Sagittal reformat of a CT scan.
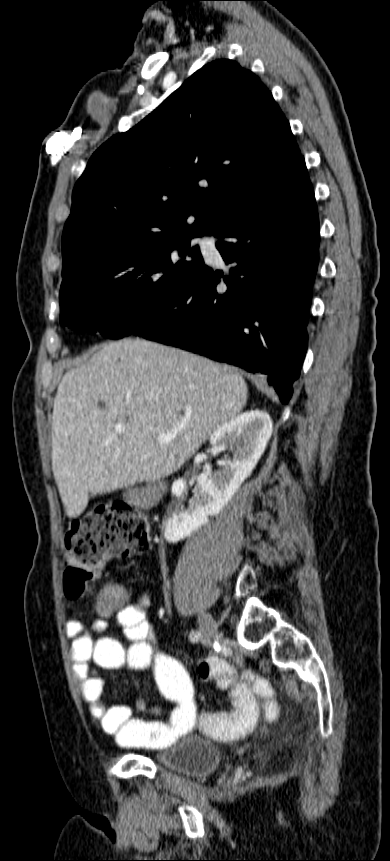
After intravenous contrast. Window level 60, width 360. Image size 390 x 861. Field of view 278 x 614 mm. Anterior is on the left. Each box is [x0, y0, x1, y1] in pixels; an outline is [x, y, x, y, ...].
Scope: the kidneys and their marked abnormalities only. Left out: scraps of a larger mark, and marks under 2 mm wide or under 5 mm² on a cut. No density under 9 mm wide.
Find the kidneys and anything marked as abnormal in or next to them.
Right kidney tissue: outline [249, 410, 264, 410, 271, 417, 274, 426, 274, 431, 267, 443, 265, 450, 262, 452, 261, 458, 258, 460, 250, 475, 245, 479, 237, 491, 236, 496, 222, 511, 222, 513, 218, 514, 215, 518, 211, 518, 204, 526, 196, 530, 184, 539, 171, 543, 166, 539, 166, 526, 168, 518, 173, 514, 176, 509, 188, 508, 194, 497, 197, 480, 199, 476, 209, 467, 212, 467, 213, 470, 215, 471, 220, 463, 225, 462, 223, 459, 229, 453, 227, 450, 213, 450, 213, 447, 210, 443, 210, 436, 218, 427, 221, 427, 223, 423, 227, 423, 231, 419].